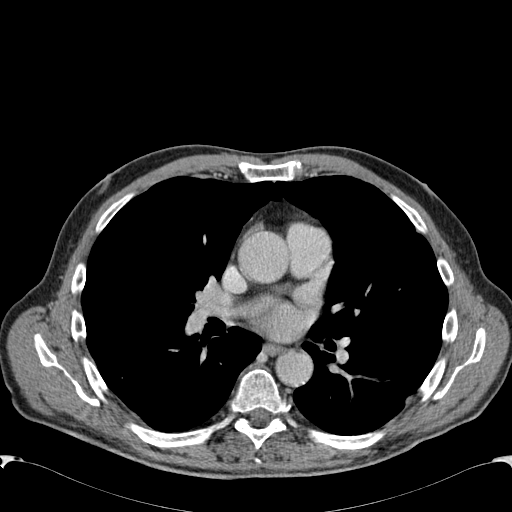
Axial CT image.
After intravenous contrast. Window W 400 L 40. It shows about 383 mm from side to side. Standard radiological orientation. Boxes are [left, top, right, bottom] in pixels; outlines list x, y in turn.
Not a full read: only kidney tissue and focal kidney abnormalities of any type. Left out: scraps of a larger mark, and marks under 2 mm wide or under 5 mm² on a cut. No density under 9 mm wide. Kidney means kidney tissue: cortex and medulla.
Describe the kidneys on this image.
This slice is about 12 cm above the level of the kidneys and shows no kidney.